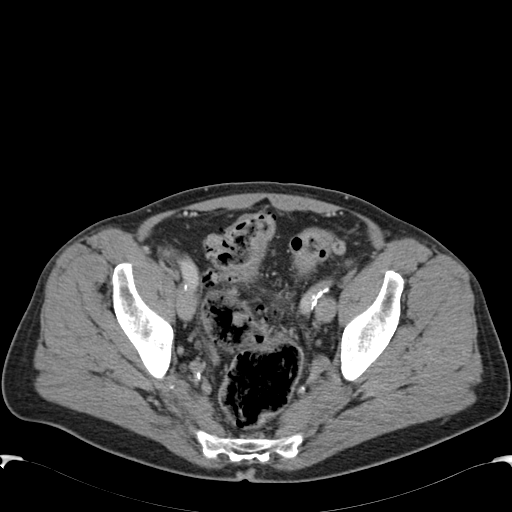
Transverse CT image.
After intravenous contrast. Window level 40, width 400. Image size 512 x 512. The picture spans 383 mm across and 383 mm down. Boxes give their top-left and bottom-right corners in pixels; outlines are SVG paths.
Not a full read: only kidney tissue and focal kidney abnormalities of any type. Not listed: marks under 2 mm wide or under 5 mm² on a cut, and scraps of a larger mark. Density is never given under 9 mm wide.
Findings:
This slice is roughly 13 cm below the level of the kidneys and shows no kidney.